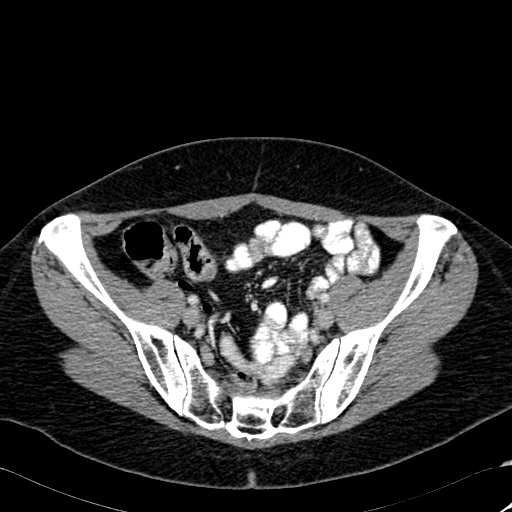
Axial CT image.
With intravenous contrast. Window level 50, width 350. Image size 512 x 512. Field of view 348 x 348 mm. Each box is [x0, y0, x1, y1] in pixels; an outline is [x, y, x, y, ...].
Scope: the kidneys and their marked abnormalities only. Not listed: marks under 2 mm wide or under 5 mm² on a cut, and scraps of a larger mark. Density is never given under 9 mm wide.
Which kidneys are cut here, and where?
This slice is about 6 cm below the level of the kidneys and shows no kidney.
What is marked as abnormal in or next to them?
None.